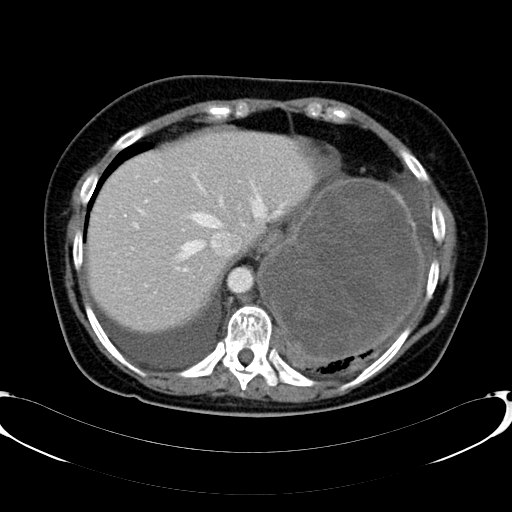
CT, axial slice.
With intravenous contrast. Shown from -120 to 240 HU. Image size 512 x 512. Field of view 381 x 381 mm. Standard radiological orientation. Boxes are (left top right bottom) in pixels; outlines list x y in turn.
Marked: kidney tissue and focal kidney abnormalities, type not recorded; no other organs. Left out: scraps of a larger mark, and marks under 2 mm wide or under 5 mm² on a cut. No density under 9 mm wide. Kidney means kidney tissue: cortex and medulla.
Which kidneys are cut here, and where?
This slice is less than 3 cm above the level of the kidneys and shows no kidney.
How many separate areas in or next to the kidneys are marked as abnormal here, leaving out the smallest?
None.